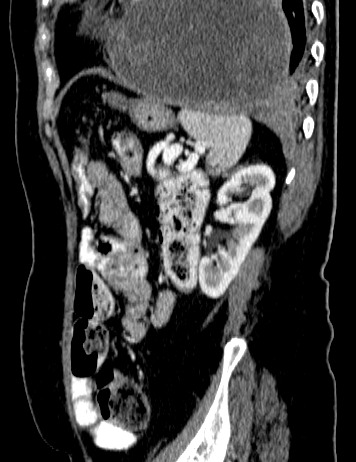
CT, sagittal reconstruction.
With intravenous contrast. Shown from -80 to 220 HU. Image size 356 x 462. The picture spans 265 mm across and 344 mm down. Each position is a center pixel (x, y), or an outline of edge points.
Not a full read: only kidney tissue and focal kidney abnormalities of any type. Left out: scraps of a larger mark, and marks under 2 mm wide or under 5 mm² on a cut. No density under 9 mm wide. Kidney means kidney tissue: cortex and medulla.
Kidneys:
Left kidney tissue: outline (251, 165) (269, 165) (275, 175) (275, 185) (270, 192) (272, 194) (272, 209) (259, 233) (256, 242) (250, 249) (245, 260) (243, 261) (237, 274) (229, 286) (219, 298) (211, 298) (204, 292) (200, 286) (199, 264) (203, 258) (209, 258) (213, 254) (216, 254) (220, 258) (221, 258) (224, 255) (227, 242) (234, 229) (235, 221) (235, 219) (233, 217) (234, 215) (232, 212) (228, 210) (219, 209) (219, 186) (229, 177) (232, 177) (236, 171) (243, 169) (245, 167) (249, 167).
The left kidney shows no marked lesion here.